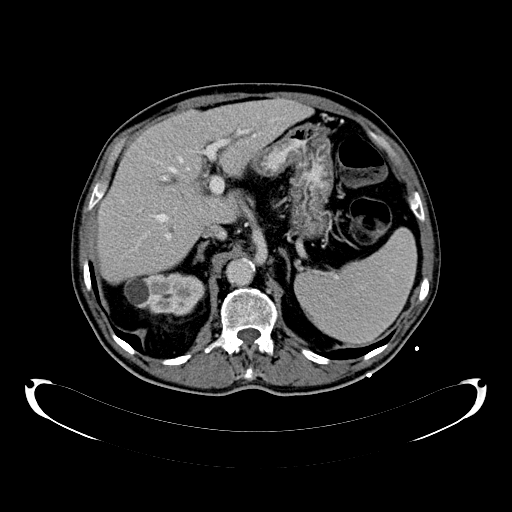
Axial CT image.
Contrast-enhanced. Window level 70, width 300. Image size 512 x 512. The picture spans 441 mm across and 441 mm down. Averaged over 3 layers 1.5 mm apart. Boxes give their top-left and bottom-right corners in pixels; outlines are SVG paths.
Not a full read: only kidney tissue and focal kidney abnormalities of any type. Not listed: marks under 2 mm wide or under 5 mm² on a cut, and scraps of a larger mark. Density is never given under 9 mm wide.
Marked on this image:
Right kidney tissue: outline M169 273H183L190 275L198 279L202 284L204 288L203 299L195 310L190 311V313L181 317L170 313H164L162 315L160 314L154 316L145 310L139 309L134 305L146 302L150 296L149 286L143 278H147L153 274H164V276L167 278L169 276Z. The left kidney is not seen on this cut.
2.4 x 2.1 cm focal abnormality of the right kidney, lateral part, at x1=124 y1=276 x2=151 y2=305; average density 5 HU, close to water in density, hypodense to the adjacent parenchyma (95 HU). Focal abnormality of the right kidney, at x1=163 y1=272 x2=170 y2=279; under 5 mm on this cut. Focal abnormality of the right kidney, at x1=179 y1=301 x2=184 y2=308; under 5 mm on this cut.